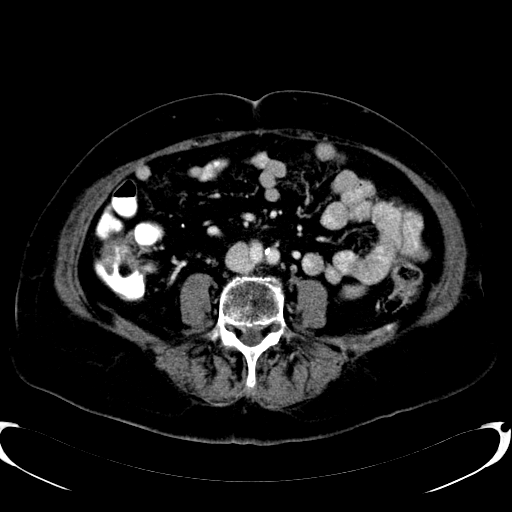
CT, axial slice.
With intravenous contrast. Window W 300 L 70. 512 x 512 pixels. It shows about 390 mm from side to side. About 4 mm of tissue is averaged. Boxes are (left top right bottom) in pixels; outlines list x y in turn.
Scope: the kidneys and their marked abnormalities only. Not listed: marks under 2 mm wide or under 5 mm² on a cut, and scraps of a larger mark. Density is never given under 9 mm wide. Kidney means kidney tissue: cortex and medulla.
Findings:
This slice is less than 3 cm below the level of the kidney and shows no kidney.